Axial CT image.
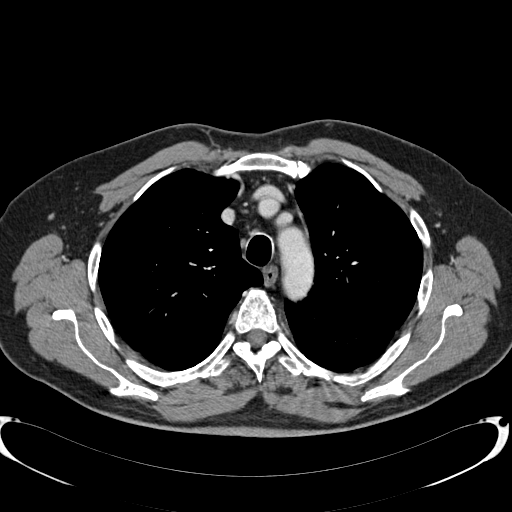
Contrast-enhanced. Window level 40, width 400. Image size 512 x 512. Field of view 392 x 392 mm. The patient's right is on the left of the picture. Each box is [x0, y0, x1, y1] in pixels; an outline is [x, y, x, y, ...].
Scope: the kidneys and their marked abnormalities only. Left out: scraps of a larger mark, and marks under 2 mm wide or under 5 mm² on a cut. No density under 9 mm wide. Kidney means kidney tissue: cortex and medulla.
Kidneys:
This slice is about 21 cm above the level of the kidneys and shows no kidney.